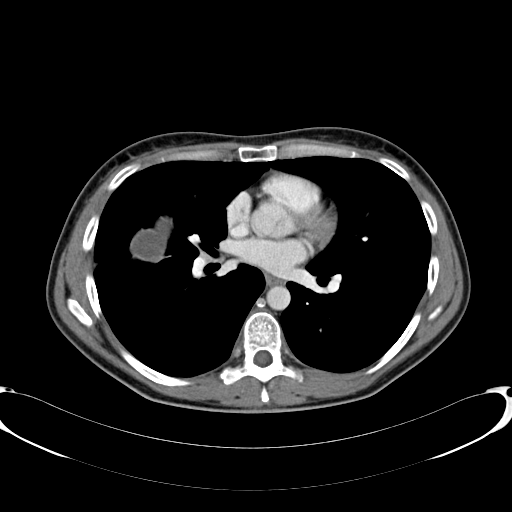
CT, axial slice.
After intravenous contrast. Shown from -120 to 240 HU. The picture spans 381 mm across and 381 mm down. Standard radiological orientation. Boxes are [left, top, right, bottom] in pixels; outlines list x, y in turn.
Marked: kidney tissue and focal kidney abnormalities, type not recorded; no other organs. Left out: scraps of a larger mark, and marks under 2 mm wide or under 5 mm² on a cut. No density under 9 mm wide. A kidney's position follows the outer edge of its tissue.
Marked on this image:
The slice lies above the level of the kidneys, by roughly 11 cm; no kidney tissue is cut.